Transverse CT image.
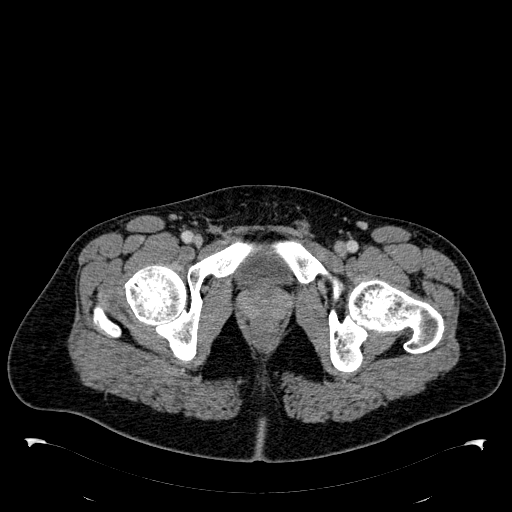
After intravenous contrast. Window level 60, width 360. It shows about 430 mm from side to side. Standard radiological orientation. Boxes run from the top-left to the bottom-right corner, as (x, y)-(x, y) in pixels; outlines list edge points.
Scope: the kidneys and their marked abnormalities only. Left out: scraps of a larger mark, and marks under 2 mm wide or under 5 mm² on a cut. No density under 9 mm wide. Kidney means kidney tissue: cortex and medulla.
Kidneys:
The slice lies below the level of the kidneys, by roughly 22 cm; no kidney tissue is cut.